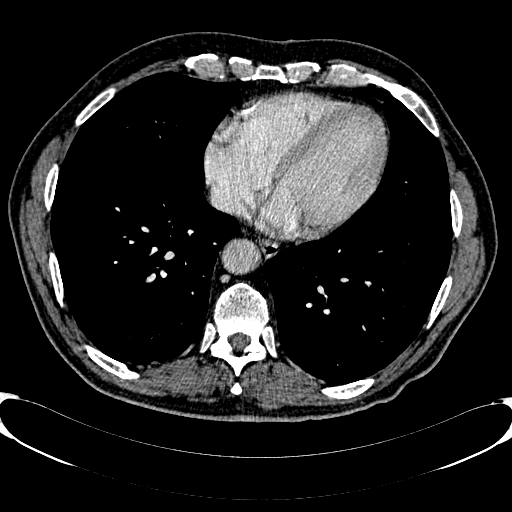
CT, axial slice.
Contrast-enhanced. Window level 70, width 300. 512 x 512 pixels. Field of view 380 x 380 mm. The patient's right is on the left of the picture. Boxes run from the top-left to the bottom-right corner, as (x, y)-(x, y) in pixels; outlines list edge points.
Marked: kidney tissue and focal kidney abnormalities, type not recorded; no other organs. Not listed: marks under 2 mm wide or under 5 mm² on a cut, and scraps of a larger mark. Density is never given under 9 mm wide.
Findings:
The slice lies above the level of the kidneys, by roughly 8 cm; no kidney tissue is cut.